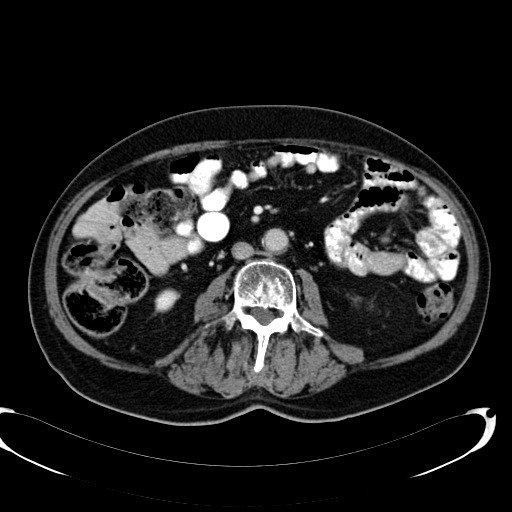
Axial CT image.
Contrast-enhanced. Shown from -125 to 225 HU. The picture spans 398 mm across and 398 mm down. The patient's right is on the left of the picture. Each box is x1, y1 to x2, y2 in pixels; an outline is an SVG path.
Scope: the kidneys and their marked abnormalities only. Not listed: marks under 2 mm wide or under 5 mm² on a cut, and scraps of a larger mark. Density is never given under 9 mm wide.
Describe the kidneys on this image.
Right kidney tissue: outline M165 290L174 291L177 294V298L174 304L168 310L164 312H159L156 309L155 306L156 298L161 292Z, at the level of its lower third. The left kidney ends at about this level.
No abnormality is recorded in the right kidney on this cut.